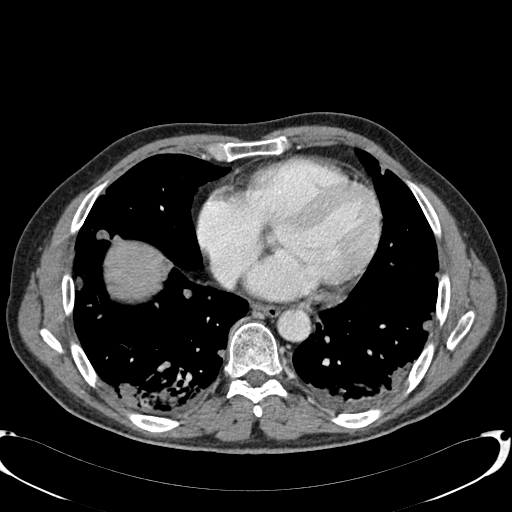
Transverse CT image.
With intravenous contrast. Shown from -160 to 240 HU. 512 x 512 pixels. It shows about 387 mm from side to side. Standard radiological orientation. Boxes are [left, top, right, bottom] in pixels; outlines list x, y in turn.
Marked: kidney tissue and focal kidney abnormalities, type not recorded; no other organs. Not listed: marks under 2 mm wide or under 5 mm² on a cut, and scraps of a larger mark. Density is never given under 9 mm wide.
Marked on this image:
This slice is about 8 cm above the level of the kidney and shows no kidney.